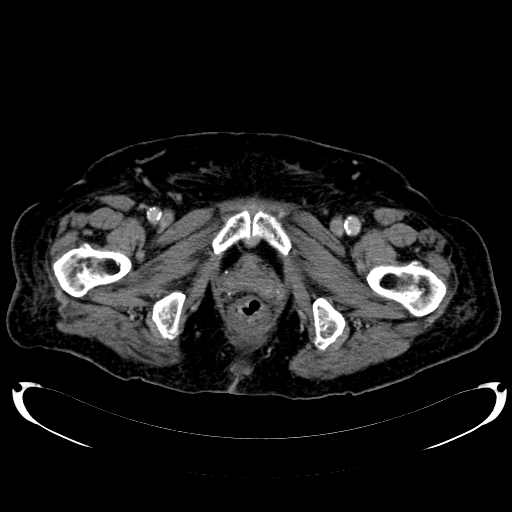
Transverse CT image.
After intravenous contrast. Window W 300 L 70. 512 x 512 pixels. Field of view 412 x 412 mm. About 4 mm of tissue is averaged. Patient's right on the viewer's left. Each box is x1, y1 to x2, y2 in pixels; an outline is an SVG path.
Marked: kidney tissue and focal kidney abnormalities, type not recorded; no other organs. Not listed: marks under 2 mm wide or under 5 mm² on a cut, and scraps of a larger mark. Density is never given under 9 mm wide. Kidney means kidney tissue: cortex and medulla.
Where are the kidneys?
No kidney is on this slice, which lies about 19 cm below the level of the kidneys.
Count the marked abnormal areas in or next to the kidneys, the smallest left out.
None.